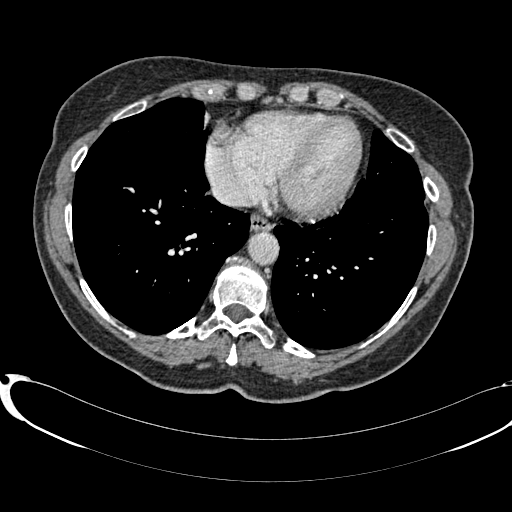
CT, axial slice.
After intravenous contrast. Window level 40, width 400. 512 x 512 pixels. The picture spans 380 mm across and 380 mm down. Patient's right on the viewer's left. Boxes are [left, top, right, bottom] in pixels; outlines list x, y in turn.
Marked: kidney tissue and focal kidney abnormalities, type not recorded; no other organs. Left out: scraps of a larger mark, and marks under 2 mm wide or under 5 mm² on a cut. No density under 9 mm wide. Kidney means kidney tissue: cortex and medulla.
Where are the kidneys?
No kidney is on this slice, which lies about 9 cm above the level of the kidneys.
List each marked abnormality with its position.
None.